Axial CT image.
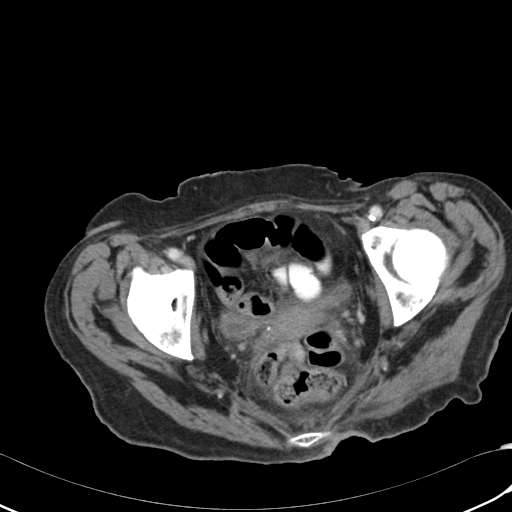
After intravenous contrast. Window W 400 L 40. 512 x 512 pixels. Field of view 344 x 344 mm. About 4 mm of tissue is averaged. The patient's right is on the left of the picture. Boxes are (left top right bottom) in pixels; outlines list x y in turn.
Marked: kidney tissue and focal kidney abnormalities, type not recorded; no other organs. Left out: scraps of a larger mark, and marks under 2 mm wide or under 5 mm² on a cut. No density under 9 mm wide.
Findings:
This slice is about 15 cm below the level of the kidneys and shows no kidney.